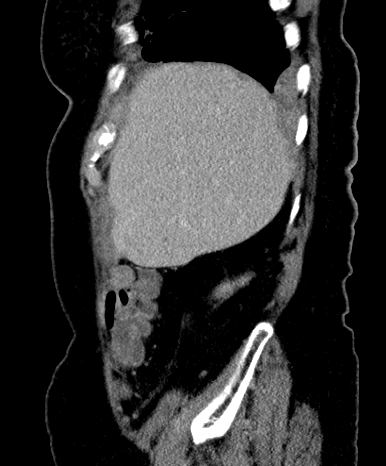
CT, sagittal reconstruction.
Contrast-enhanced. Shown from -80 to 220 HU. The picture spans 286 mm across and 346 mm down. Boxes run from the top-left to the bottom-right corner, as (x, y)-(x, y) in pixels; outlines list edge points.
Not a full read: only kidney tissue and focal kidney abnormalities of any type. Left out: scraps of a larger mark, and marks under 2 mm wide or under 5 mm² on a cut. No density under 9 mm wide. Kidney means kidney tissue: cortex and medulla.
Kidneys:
Right kidney tissue: outline (245, 274) (250, 274) (251, 280) (245, 287) (242, 287) (238, 290) (232, 292) (227, 296) (218, 296) (216, 294) (217, 289) (222, 285) (226, 283) (229, 283) (235, 278) (240, 277).
No lesion is recorded in the right kidney on this cut.